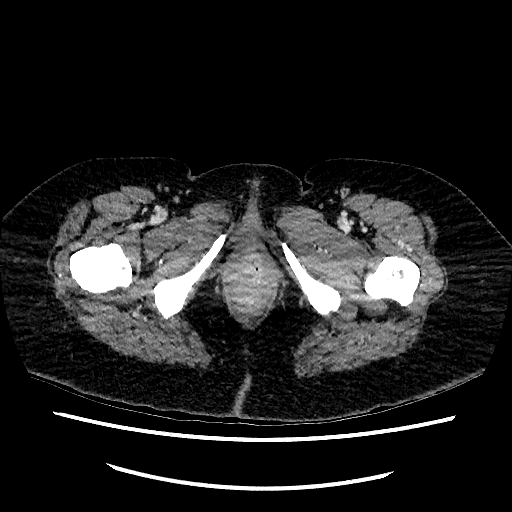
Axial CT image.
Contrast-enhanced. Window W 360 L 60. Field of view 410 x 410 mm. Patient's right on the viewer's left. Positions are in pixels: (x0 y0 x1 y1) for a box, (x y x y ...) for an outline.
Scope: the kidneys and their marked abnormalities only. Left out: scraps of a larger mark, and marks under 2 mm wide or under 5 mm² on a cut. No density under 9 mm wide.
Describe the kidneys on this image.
No kidney is on this slice, which lies roughly 18 cm below the level of the kidneys.